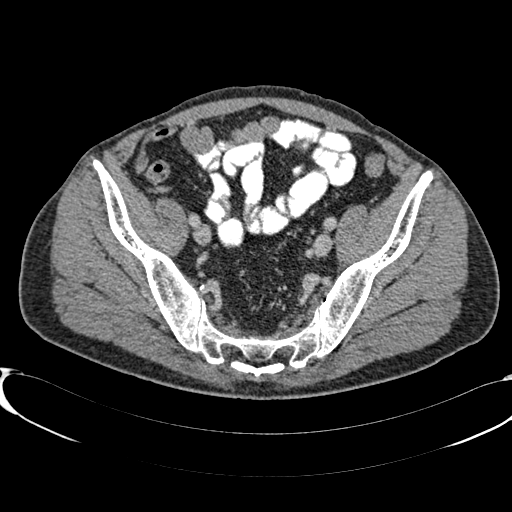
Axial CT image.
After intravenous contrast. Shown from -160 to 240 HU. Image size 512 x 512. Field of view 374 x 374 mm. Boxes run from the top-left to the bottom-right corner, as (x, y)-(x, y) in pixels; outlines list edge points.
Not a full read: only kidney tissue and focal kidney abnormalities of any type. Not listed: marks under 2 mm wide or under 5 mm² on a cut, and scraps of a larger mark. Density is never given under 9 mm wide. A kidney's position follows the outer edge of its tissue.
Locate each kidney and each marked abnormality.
This slice is about 12 cm below the level of the kidneys and shows no kidney.